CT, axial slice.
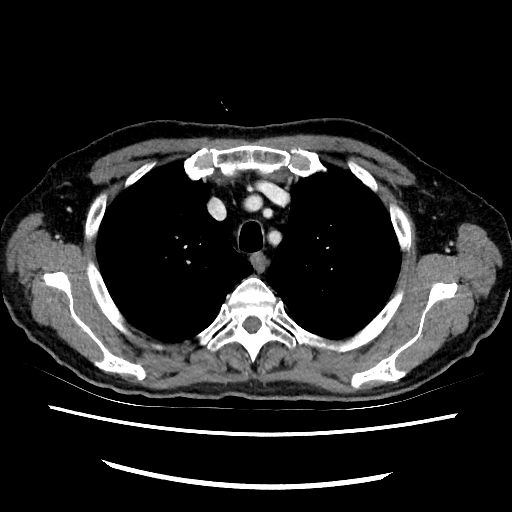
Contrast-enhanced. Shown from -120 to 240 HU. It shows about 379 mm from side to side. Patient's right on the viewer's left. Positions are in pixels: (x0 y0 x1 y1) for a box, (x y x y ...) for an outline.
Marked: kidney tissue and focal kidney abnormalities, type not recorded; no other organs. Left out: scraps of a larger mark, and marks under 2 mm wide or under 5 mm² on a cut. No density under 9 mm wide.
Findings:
The slice lies above the level of the kidneys, by about 23 cm; no kidney tissue is cut.